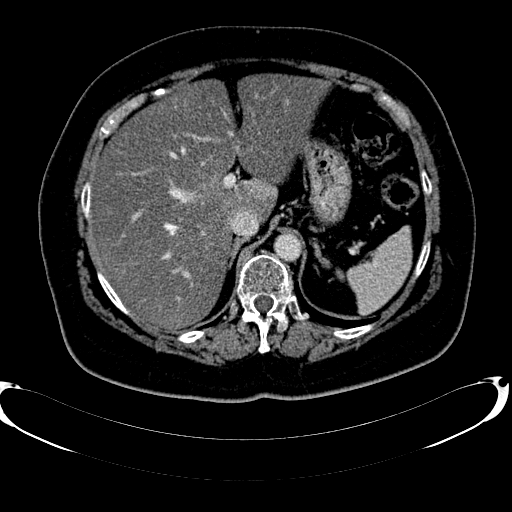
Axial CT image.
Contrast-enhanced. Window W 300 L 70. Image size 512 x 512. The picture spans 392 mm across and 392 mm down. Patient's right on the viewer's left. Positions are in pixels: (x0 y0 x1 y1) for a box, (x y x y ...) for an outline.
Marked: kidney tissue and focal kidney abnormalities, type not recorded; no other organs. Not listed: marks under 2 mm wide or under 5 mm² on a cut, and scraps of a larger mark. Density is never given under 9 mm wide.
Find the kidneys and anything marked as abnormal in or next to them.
The slice lies above the level of the kidneys, by less than 3 cm; no kidney tissue is cut.